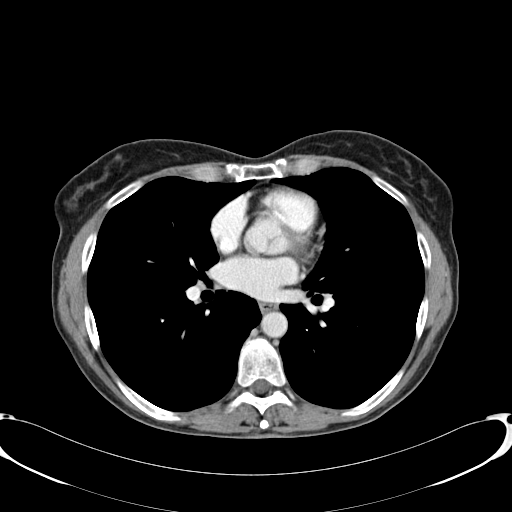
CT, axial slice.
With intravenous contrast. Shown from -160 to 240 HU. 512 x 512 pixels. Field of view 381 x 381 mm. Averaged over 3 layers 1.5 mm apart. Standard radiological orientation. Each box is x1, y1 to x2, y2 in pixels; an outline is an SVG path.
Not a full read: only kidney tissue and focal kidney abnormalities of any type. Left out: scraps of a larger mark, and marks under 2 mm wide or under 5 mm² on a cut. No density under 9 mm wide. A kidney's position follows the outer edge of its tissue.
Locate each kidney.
No kidney is on this slice, which lies roughly 12 cm above the level of the kidneys.
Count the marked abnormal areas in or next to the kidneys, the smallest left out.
None.